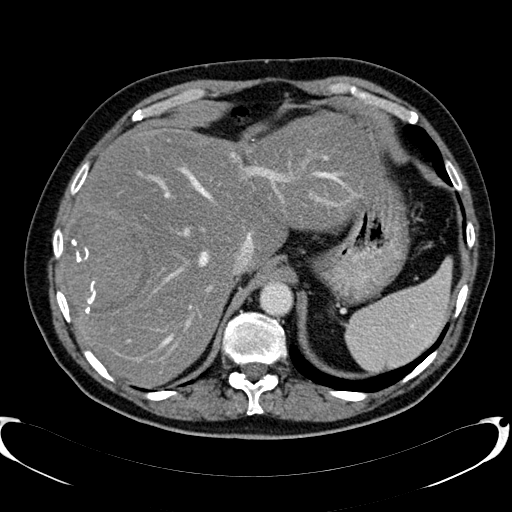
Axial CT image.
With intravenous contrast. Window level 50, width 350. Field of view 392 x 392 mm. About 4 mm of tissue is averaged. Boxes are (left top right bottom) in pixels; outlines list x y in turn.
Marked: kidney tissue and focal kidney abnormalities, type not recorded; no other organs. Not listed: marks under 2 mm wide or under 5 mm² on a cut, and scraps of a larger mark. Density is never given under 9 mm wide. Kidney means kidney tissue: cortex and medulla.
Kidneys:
The slice lies above the level of the kidneys, by less than 3 cm; no kidney tissue is cut.